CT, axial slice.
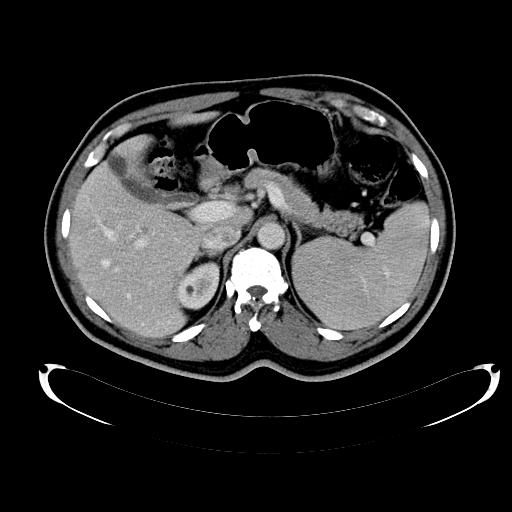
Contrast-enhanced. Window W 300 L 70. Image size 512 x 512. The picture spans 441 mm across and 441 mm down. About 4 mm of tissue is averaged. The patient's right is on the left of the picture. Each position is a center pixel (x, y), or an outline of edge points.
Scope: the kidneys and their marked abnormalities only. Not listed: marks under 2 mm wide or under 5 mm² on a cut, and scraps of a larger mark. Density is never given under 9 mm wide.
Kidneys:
Right kidney tissue: outline (204, 264) (217, 265) (219, 273) (217, 289) (214, 296) (202, 308) (187, 308) (176, 301) (176, 288) (178, 287) (179, 282) (183, 276) (191, 272) (194, 268); the slice crosses its upper pole. No left kidney on this image.
The right kidney has a focal abnormality of 0.8 x 0.8 cm, at center (189, 290).